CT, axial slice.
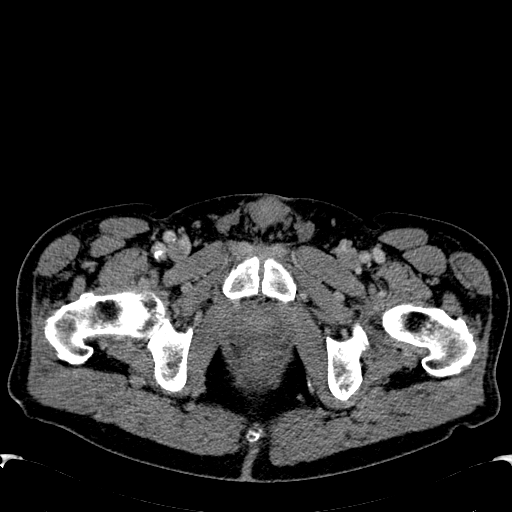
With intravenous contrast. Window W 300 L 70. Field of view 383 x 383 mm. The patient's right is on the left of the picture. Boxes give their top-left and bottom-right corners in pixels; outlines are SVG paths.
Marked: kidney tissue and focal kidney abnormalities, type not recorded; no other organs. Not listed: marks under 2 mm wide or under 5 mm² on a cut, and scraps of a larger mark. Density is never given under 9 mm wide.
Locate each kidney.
This slice is roughly 20 cm below the level of the kidneys and shows no kidney.
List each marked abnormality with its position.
None.